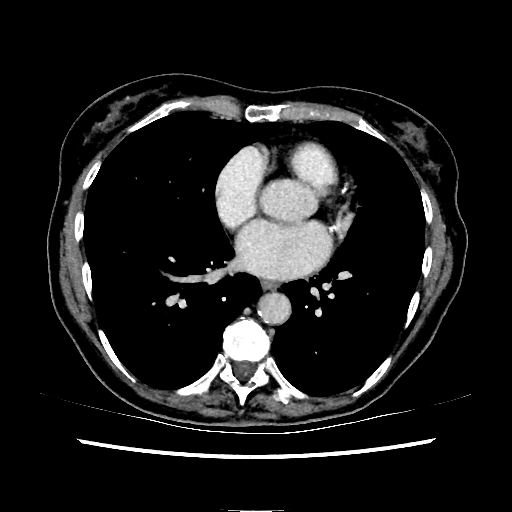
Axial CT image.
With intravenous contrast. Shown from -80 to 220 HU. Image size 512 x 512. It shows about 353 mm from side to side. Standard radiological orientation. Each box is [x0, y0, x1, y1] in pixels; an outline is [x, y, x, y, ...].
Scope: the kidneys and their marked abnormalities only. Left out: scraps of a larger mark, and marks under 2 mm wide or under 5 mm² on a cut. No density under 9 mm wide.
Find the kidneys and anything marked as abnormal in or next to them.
This slice is roughly 10 cm above the level of the kidneys and shows no kidney.